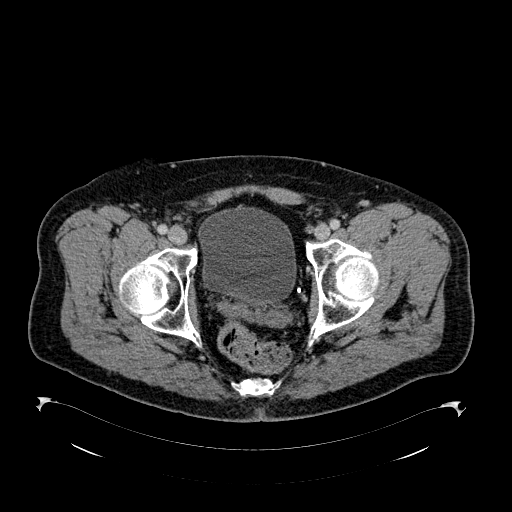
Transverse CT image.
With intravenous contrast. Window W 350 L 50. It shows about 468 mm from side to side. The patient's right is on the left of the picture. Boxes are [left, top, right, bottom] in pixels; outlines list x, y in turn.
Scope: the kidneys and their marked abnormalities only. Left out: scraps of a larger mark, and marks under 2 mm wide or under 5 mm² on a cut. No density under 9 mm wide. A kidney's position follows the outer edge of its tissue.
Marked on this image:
No kidney is on this slice, which lies about 20 cm below the level of the kidneys.